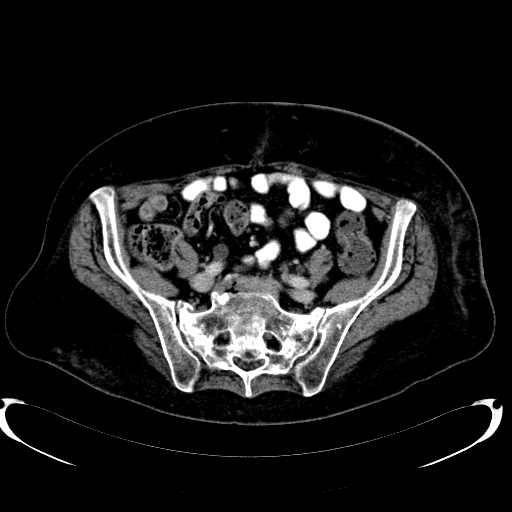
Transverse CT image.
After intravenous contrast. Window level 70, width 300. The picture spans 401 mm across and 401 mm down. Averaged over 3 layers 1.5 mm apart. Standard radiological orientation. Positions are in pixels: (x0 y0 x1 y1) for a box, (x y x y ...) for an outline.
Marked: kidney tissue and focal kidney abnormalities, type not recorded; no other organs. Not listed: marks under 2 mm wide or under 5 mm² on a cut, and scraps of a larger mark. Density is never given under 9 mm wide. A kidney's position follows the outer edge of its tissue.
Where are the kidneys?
This slice is roughly 6 cm below the level of the kidneys and shows no kidney.
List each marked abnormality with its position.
None.